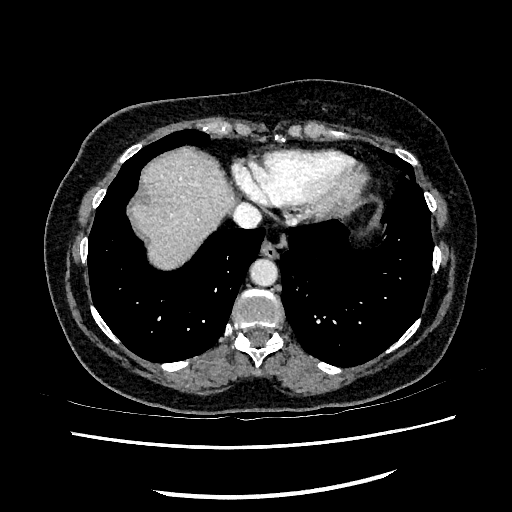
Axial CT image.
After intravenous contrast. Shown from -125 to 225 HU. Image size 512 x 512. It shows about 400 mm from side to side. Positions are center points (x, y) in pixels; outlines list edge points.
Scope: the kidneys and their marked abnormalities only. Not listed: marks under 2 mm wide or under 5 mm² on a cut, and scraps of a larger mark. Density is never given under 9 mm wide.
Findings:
The slice lies above the level of the kidneys, by about 4 cm; no kidney tissue is cut.